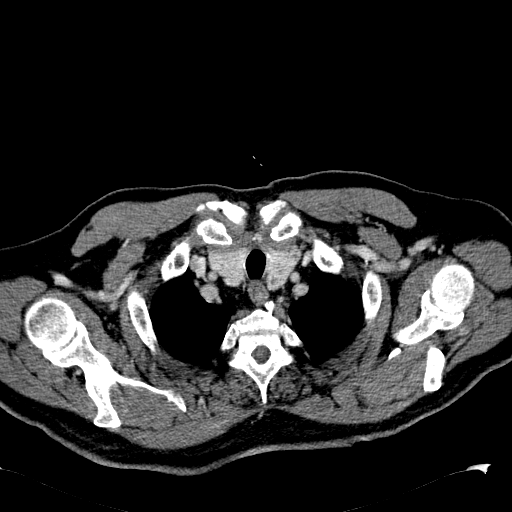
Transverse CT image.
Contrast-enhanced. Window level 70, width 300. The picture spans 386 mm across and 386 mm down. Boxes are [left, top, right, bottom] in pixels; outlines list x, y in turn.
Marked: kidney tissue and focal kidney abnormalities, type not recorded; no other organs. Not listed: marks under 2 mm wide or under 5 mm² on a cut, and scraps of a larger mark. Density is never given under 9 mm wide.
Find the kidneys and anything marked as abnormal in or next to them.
The slice lies above the level of the kidney, by roughly 29 cm; no kidney tissue is cut.